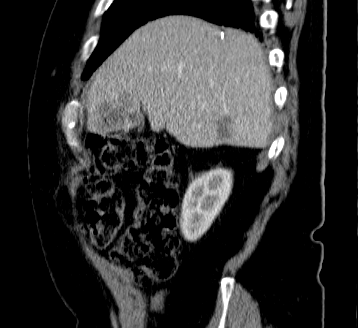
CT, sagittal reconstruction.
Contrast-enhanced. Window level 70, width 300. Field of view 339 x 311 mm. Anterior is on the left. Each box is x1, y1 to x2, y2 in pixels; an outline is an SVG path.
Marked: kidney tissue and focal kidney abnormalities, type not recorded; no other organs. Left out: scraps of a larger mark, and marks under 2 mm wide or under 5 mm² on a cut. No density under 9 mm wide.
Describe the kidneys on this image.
The right renal parenchyma is at x1=179 y1=165 x2=233 y2=243.
The right kidney shows no marked abnormality here.